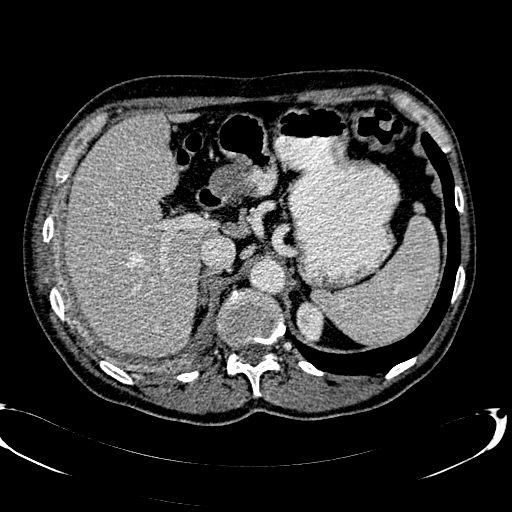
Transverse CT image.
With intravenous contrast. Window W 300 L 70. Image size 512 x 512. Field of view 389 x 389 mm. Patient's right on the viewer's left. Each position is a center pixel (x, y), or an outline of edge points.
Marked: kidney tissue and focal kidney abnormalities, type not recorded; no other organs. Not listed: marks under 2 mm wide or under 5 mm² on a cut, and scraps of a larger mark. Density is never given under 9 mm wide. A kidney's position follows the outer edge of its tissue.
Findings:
No right kidney on this image. Left kidney tissue: outline (303, 303) (311, 303) (316, 305) (320, 309) (322, 314) (324, 315) (324, 330) (322, 331) (321, 340) (314, 342) (313, 344) (308, 344) (307, 342) (305, 342) (303, 335) (300, 333) (296, 324) (297, 309), at the level of its upper third.